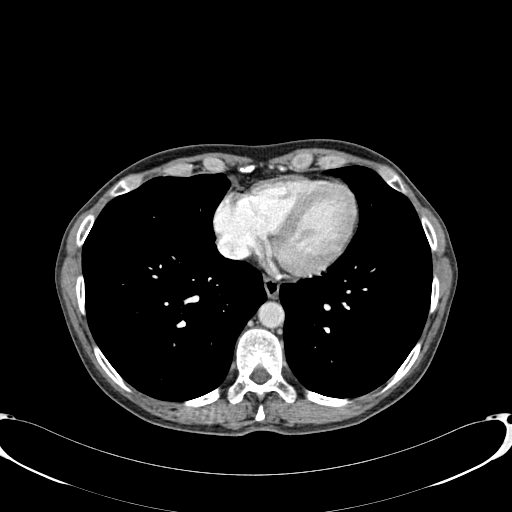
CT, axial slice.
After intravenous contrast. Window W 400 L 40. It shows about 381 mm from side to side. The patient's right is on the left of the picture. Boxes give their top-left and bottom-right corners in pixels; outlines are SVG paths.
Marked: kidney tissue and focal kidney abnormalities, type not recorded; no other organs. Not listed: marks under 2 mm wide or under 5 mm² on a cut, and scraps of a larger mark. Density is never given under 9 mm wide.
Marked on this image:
No kidney is on this slice, which lies about 7 cm above the level of the kidneys.